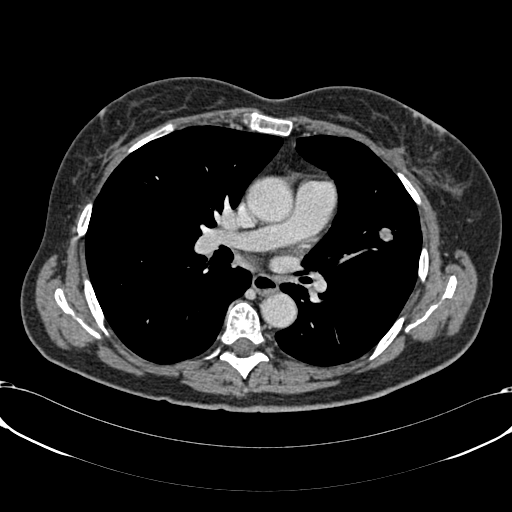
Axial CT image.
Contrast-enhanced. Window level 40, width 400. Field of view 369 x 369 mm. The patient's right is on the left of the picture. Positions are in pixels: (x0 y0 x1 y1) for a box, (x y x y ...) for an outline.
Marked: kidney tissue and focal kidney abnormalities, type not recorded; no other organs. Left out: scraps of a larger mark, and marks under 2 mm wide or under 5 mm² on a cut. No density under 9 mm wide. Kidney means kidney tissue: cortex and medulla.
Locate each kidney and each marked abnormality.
This slice is roughly 13 cm above the level of the kidneys and shows no kidney.